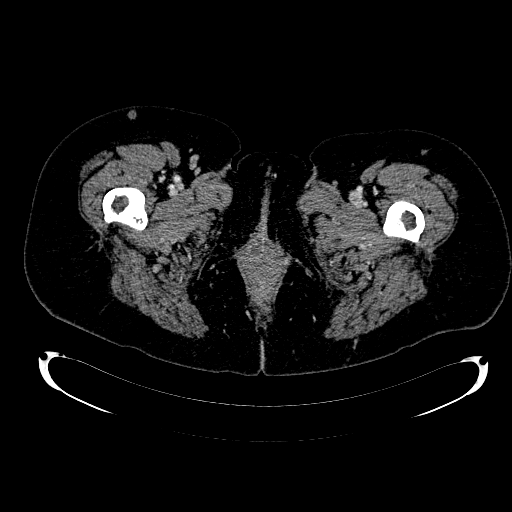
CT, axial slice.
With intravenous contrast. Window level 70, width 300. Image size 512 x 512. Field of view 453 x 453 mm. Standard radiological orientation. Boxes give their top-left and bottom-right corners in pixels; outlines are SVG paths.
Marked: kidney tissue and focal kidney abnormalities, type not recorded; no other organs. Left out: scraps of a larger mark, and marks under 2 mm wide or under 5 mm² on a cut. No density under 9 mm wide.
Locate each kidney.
The slice lies below the level of the kidneys, by about 22 cm; no kidney tissue is cut.
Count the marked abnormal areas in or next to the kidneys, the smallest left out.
None.